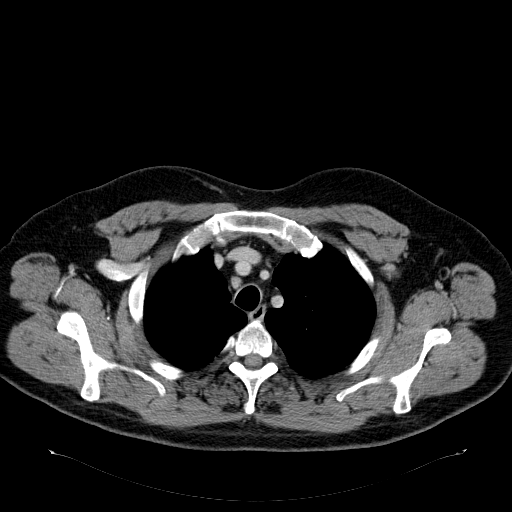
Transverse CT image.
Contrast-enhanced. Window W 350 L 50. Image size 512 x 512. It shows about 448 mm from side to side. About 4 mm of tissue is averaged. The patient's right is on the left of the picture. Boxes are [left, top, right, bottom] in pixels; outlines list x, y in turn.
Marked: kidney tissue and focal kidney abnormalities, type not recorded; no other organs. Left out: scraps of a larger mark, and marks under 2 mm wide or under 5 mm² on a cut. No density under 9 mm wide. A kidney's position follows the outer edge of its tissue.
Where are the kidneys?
No kidney is on this slice, which lies about 24 cm above the level of the kidneys.
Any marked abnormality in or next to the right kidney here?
No.
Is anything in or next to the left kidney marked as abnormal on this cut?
No.